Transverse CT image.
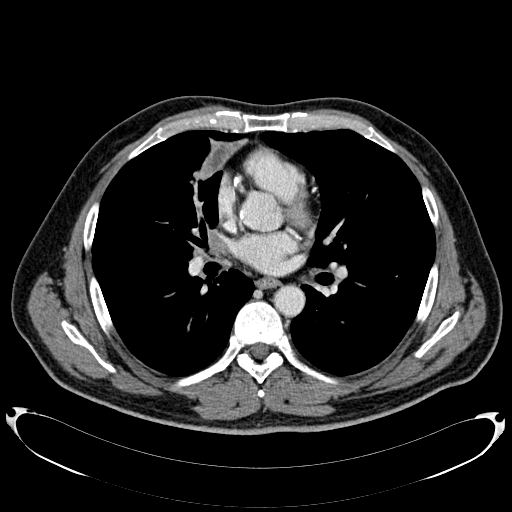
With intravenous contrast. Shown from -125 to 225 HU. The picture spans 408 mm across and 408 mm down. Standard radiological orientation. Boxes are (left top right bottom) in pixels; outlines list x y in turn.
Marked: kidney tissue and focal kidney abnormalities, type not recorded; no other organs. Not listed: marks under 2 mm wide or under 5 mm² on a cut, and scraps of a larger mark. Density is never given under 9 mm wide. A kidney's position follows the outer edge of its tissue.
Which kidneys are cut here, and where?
No kidney is on this slice, which lies about 16 cm above the level of the kidneys.
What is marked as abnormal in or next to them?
None.